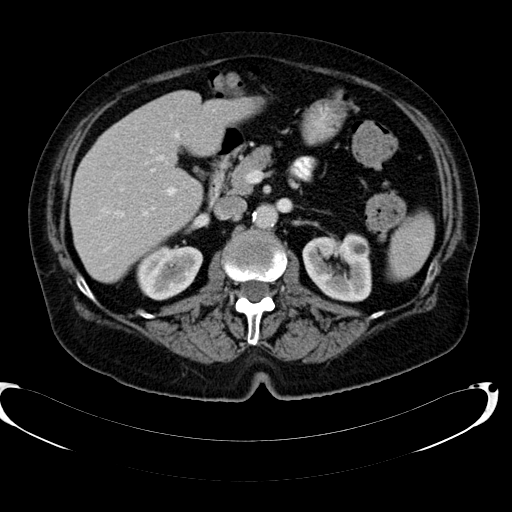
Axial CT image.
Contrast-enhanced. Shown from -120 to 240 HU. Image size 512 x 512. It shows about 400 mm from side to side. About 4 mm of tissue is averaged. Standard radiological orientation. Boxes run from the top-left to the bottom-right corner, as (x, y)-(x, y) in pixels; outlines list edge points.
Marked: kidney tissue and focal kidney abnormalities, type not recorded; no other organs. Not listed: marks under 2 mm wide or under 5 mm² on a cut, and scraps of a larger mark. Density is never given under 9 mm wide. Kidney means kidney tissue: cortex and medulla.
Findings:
The right renal parenchyma is at (135, 244)-(205, 302), cut through its upper third. The left renal parenchyma is at (300, 232)-(373, 303).
Lesion of the left kidney, anterolateral part, 1.0 x 0.8 cm, at (352, 242)-(367, 255).
No focal abnormality is marked in the right kidney on this image.